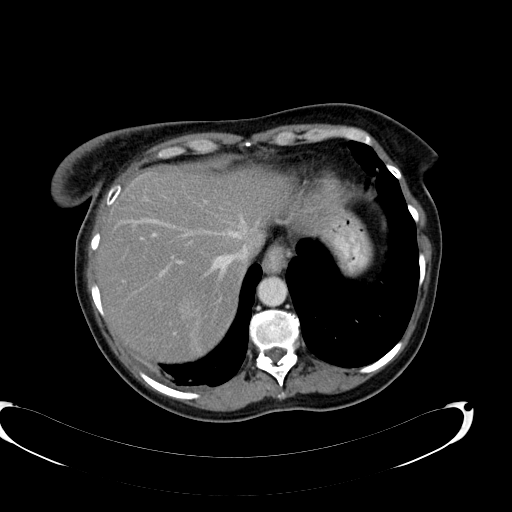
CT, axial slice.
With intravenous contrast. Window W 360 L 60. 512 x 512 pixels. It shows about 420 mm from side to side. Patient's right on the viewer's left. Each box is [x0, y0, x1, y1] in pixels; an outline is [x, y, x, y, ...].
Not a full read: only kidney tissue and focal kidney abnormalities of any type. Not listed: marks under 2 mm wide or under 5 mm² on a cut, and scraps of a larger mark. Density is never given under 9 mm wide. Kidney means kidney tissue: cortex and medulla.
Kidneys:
No kidney is on this slice, which lies about 3 cm above the level of the kidneys.